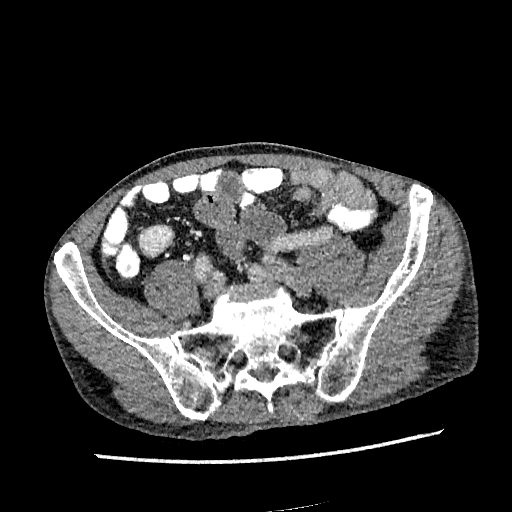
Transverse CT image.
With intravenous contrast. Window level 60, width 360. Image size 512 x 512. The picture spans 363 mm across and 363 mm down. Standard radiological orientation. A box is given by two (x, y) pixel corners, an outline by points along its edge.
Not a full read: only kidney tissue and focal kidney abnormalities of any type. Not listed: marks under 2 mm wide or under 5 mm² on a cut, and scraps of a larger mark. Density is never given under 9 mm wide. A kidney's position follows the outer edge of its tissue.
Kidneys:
The slice lies below the level of the kidneys, by roughly 5 cm; no kidney tissue is cut.